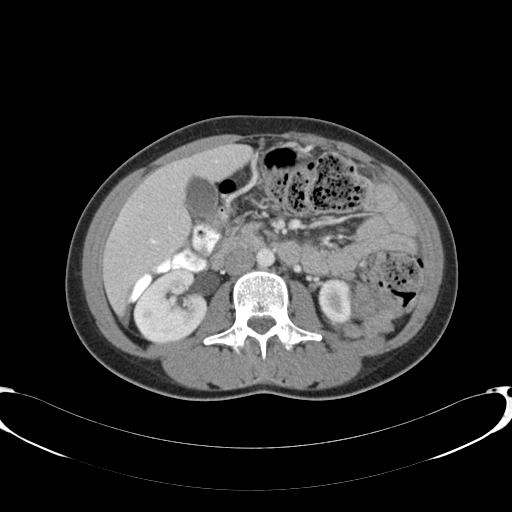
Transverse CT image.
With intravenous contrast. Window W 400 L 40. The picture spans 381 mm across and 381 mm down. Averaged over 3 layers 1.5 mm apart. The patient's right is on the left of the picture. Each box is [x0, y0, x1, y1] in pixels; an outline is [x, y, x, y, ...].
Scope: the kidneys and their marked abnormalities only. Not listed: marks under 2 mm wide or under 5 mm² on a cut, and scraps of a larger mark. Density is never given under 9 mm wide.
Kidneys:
Right kidney tissue: [132, 269, 208, 343]; the slice crosses its middle third. Left kidney tissue: [317, 278, 353, 330].
| Finding | Site and notes | Size | Density | Location |
|---|---|---|---|---|
| focal lesion, left kidney | - | 48 mm | mean about 55 HU, hypodense to the adjacent parenchyma (150 HU) | outline [359, 286, 369, 286, 397, 300, 399, 309, 390, 321, 390, 324, 393, 327, 389, 333, 380, 333, 378, 334, 380, 336, 375, 337, 375, 339, 343, 336, 346, 335, 342, 334, 343, 332, 340, 331, 342, 329, 342, 328, 339, 326, 364, 326, 360, 325, 361, 324, 354, 317, 351, 311, 354, 293, 356, 288] |
No focal abnormality is marked in the right kidney on this image.